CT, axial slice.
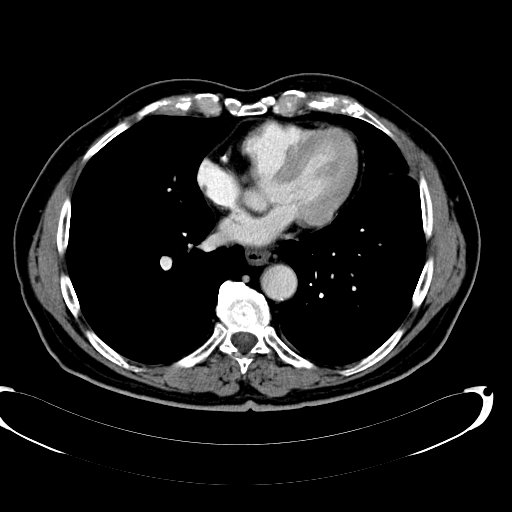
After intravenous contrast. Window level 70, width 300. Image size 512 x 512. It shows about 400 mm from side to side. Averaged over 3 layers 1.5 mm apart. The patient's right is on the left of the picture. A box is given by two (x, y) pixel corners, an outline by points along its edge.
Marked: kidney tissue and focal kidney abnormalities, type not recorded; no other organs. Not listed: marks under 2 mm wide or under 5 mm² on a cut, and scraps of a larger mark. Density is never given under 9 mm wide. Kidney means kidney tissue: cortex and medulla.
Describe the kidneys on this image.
No kidney is on this slice, which lies roughly 12 cm above the level of the kidney.